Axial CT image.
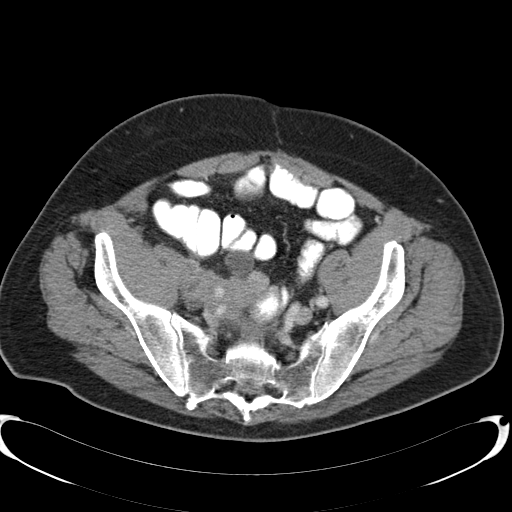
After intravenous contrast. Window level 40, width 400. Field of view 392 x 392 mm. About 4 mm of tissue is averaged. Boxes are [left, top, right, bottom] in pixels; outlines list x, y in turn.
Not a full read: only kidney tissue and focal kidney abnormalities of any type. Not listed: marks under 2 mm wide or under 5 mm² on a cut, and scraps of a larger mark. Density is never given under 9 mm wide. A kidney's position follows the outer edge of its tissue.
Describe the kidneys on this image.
This slice is about 8 cm below the level of the kidneys and shows no kidney.